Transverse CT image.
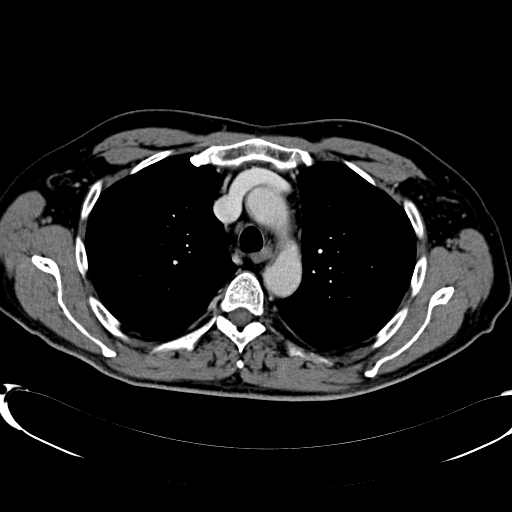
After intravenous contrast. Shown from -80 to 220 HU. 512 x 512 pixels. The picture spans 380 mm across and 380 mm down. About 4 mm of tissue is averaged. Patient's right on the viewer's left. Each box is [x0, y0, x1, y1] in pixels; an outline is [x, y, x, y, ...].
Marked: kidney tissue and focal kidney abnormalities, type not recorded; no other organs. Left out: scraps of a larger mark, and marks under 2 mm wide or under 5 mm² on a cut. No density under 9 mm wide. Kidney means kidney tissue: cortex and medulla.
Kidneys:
The slice lies above the level of the kidney, by roughly 24 cm; no kidney tissue is cut.